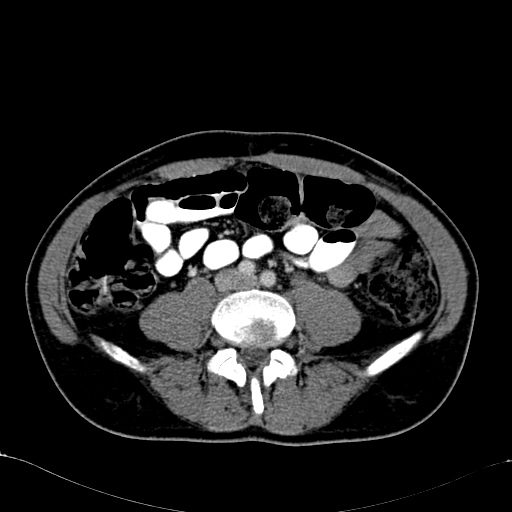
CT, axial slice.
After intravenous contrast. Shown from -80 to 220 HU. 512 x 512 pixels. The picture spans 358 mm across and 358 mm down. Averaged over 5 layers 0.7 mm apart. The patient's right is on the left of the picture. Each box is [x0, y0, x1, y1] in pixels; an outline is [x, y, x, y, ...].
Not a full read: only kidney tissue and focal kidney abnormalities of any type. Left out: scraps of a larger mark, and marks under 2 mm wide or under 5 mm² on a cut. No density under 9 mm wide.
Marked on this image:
No kidney is on this slice, which lies less than 3 cm below the level of the kidney.